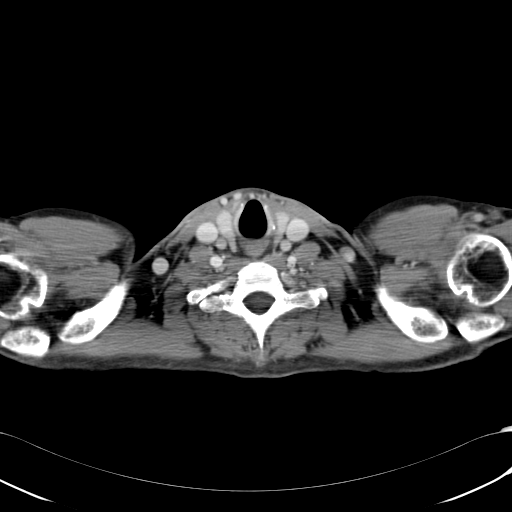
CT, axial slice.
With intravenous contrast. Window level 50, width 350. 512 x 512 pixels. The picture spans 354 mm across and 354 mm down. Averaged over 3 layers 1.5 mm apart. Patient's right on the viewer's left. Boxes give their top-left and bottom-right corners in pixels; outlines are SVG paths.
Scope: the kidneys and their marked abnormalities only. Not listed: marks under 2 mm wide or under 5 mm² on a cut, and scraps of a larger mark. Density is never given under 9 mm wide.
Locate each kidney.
This slice is about 32 cm above the level of the kidneys and shows no kidney.
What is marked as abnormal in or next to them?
None.